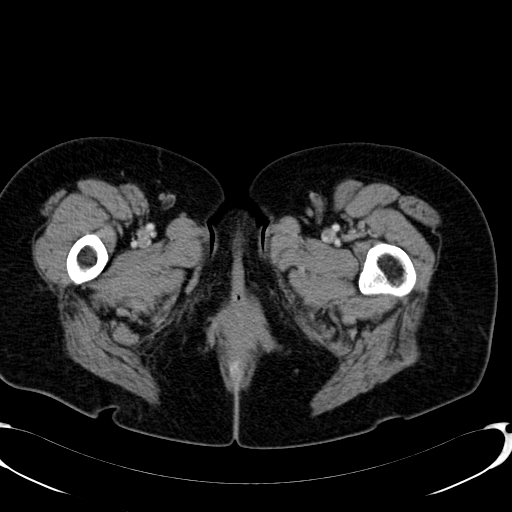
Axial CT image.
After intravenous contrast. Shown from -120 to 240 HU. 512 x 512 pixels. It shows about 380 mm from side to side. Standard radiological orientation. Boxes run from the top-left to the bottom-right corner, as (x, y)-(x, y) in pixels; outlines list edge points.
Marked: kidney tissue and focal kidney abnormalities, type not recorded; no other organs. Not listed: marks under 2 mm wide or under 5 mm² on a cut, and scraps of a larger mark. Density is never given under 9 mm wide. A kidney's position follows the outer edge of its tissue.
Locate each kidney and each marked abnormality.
The slice lies below the level of the kidneys, by about 23 cm; no kidney tissue is cut.